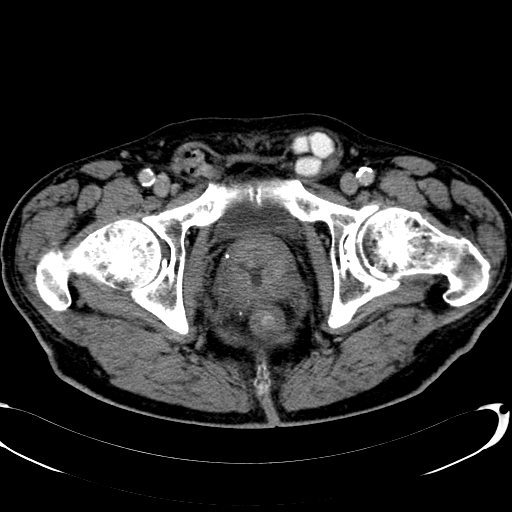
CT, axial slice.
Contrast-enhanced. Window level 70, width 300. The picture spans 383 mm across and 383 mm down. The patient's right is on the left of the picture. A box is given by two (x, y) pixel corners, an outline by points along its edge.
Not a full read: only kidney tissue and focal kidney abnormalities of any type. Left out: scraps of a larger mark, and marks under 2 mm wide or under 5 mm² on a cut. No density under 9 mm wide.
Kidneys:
No kidney is on this slice, which lies about 12 cm below the level of the kidneys.